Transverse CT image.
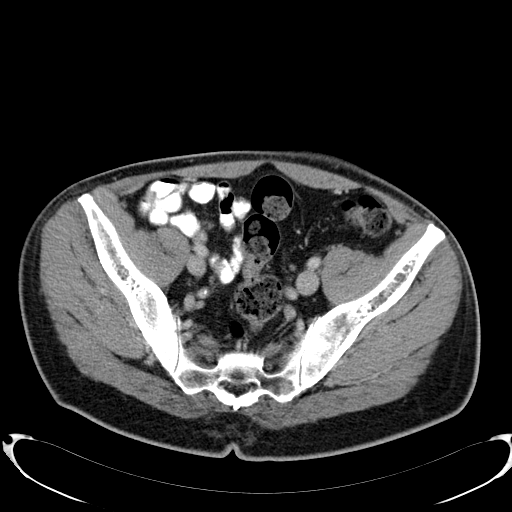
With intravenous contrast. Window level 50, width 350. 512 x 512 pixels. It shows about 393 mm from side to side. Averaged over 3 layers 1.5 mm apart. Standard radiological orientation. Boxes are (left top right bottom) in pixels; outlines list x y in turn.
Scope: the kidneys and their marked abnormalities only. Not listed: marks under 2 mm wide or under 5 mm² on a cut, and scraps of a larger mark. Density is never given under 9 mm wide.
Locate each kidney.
This slice is about 10 cm below the level of the kidneys and shows no kidney.
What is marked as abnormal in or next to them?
None.